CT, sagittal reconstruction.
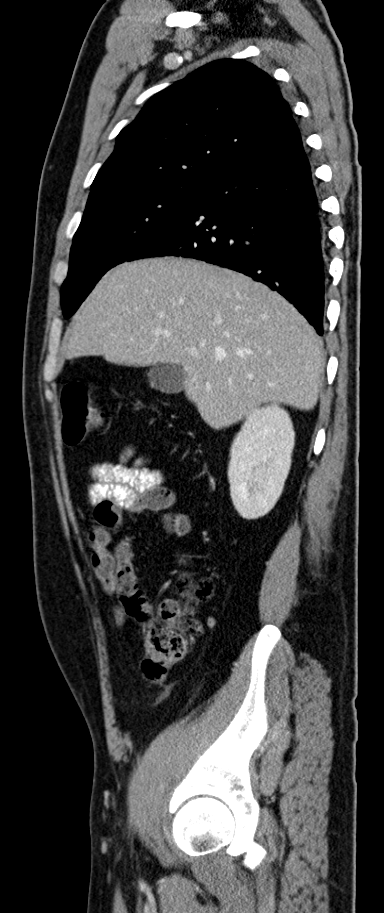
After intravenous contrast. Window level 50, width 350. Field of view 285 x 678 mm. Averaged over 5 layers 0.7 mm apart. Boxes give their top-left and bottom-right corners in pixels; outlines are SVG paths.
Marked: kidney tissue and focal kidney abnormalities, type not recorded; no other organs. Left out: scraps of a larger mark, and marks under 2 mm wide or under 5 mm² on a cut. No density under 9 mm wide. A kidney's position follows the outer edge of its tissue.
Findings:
Right kidney tissue: x1=227 y1=405 x2=296 y2=521.
No focal abnormality is marked in the right kidney on this image.